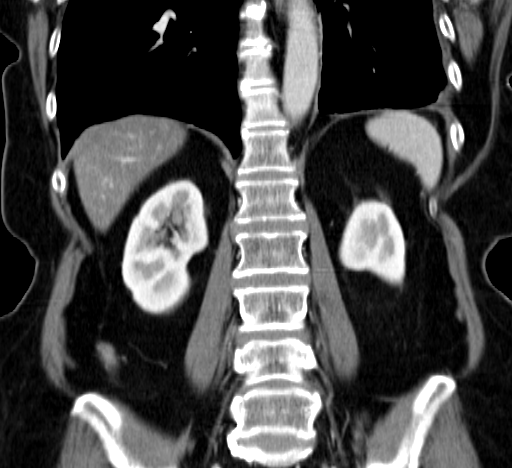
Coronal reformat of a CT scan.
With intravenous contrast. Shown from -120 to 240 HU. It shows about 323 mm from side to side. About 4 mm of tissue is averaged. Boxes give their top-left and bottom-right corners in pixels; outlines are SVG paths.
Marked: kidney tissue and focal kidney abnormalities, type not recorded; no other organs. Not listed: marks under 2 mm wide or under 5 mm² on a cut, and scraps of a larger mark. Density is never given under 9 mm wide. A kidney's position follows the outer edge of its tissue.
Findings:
Right kidney tissue: x1=120 y1=176 x2=209 y2=315. Left kidney tissue: x1=339 y1=199 x2=407 y2=283.
No focal abnormality is marked in either kidney on this image.